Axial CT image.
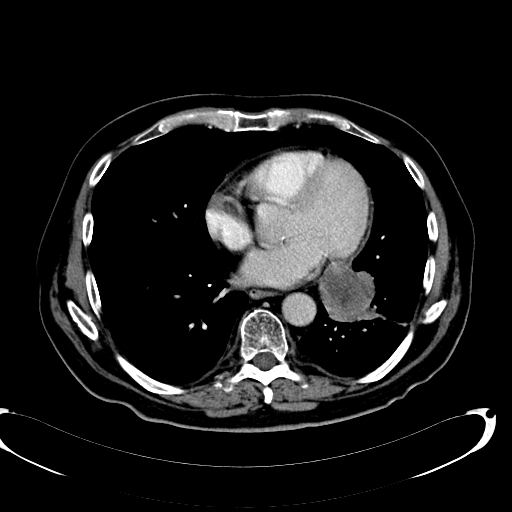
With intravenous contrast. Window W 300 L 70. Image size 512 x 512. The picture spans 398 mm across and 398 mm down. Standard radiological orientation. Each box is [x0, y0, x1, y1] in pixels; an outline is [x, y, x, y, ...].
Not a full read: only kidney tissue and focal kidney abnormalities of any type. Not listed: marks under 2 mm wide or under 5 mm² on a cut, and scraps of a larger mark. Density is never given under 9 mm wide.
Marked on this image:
No kidney is on this slice, which lies roughly 10 cm above the level of the kidneys.